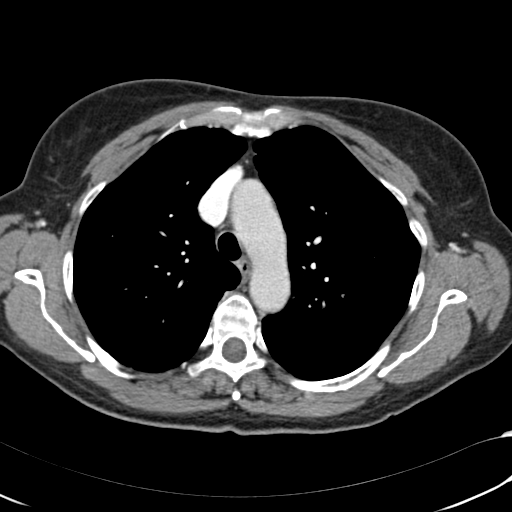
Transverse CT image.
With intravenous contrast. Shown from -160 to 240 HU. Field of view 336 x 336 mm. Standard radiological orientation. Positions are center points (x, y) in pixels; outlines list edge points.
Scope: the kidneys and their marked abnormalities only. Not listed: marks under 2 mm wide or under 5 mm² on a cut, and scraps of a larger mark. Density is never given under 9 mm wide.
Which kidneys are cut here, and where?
The slice lies above the level of the kidneys, by roughly 19 cm; no kidney tissue is cut.
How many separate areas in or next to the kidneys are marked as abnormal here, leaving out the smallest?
None.